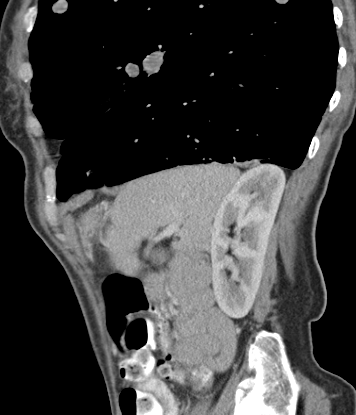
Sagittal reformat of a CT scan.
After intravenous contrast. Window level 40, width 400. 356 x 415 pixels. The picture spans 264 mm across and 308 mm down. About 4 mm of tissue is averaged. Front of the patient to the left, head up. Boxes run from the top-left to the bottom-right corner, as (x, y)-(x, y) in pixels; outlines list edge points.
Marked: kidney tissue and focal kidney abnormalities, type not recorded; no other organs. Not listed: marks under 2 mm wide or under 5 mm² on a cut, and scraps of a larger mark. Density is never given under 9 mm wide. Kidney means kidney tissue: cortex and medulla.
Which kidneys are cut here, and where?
Left kidney (209, 162)-(288, 321).
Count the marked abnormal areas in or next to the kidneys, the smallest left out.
None.
No focal abnormality is marked in the left kidney on this image.